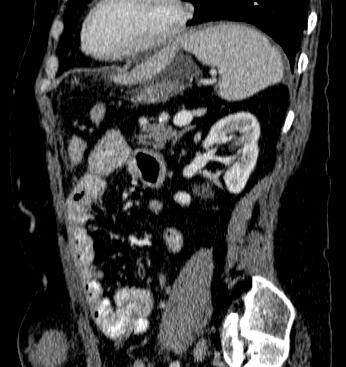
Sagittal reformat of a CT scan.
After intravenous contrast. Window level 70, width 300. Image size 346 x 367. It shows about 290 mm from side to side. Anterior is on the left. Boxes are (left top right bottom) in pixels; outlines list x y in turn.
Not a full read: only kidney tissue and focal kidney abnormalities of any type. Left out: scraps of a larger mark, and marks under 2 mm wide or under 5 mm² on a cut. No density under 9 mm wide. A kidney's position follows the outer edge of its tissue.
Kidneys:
Left kidney tissue: in two parts, outline (177 192 186 192 191 197 190 204 184 208 174 200 174 194) and outline (239 111 248 111 254 115 259 124 260 136 258 141 258 158 245 188 240 193 229 193 226 182 224 180 224 172 226 168 236 160 239 154 239 150 235 146 234 139 229 138 218 146 216 152 207 152 204 149 203 143 211 127 216 122 218 122 225 116 233 115).
Marked area at the sinus of the left kidney, at (191 182 215 198); only its edge is cut here; possibly part of the collecting system rather than a lesion.